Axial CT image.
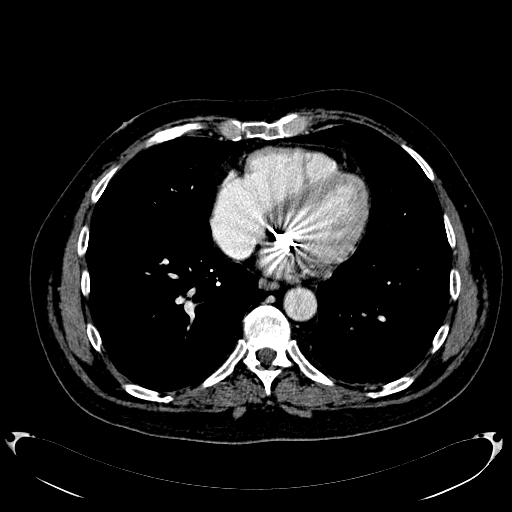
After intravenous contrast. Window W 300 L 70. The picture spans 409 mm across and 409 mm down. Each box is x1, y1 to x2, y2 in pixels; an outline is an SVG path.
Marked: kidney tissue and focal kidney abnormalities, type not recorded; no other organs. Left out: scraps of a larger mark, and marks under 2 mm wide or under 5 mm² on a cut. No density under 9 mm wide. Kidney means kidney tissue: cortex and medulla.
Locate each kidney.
This slice is roughly 6 cm above the level of the kidneys and shows no kidney.
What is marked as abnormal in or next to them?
None.